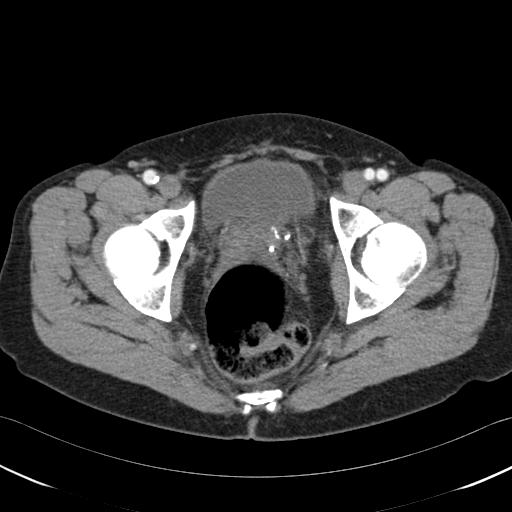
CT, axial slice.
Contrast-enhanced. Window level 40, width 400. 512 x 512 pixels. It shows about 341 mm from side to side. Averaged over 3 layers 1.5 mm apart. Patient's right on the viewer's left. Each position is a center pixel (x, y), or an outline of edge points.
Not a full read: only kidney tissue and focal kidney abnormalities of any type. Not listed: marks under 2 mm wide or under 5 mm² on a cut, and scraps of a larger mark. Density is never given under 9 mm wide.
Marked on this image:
This slice is about 17 cm below the level of the kidneys and shows no kidney.